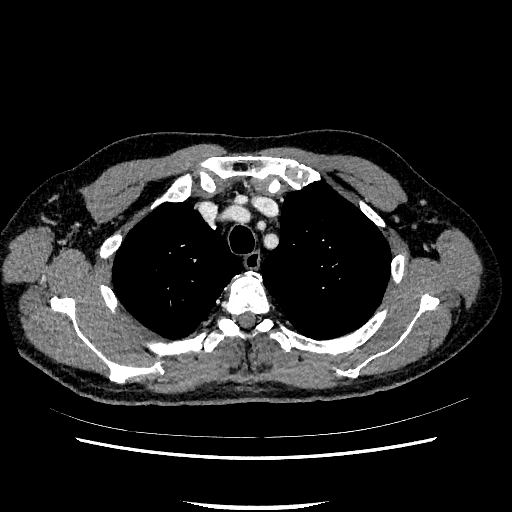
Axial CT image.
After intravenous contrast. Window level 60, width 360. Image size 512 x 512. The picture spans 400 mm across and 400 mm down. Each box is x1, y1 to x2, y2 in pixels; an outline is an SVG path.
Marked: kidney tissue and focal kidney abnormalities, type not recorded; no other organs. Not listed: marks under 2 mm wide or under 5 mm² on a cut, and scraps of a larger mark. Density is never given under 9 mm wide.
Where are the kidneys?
No kidney is on this slice, which lies roughly 22 cm above the level of the kidneys.
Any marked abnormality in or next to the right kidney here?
No.
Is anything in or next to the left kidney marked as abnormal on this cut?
No.